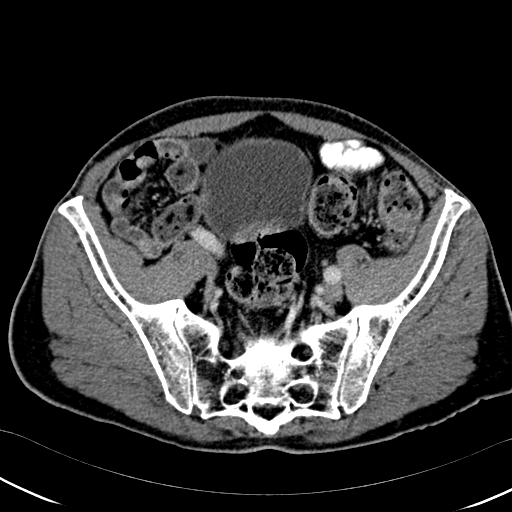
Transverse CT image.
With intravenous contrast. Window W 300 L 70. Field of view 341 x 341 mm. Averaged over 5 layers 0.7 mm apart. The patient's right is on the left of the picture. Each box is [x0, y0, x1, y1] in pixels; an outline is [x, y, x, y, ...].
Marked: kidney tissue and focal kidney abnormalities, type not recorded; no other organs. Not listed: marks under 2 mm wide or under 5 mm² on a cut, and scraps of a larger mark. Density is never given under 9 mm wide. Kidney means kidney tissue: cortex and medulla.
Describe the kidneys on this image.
This slice is about 10 cm below the level of the kidneys and shows no kidney.